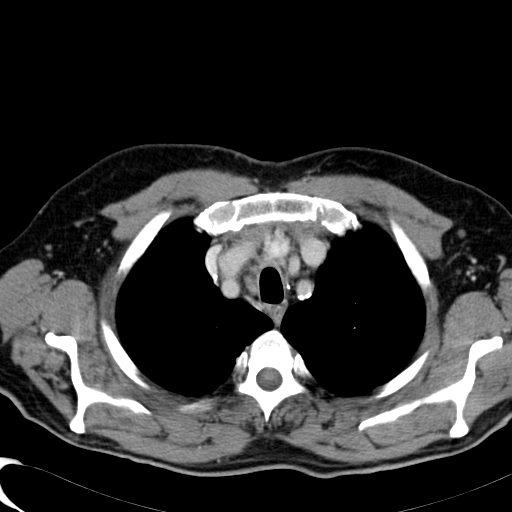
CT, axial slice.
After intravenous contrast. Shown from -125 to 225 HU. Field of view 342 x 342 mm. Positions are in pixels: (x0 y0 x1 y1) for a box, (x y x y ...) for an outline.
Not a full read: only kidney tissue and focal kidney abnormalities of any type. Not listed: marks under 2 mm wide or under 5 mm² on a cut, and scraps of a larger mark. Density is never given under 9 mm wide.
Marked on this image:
The slice lies above the level of the kidneys, by roughly 24 cm; no kidney tissue is cut.